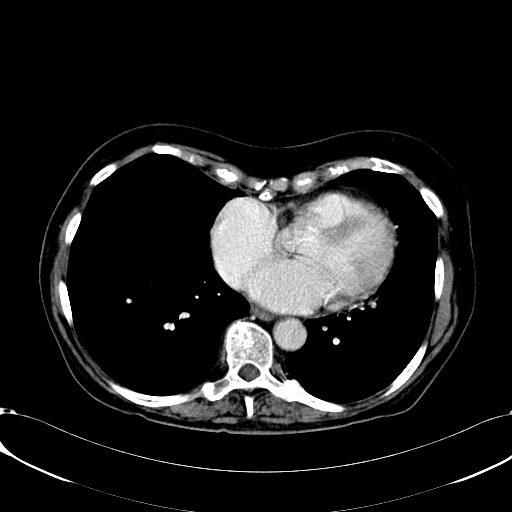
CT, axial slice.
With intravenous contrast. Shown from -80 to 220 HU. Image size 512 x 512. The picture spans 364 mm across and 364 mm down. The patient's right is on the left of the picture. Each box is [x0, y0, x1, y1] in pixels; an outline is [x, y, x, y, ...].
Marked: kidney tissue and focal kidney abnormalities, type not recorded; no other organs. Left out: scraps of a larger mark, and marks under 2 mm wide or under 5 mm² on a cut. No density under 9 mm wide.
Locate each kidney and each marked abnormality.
This slice is roughly 11 cm above the level of the kidneys and shows no kidney.